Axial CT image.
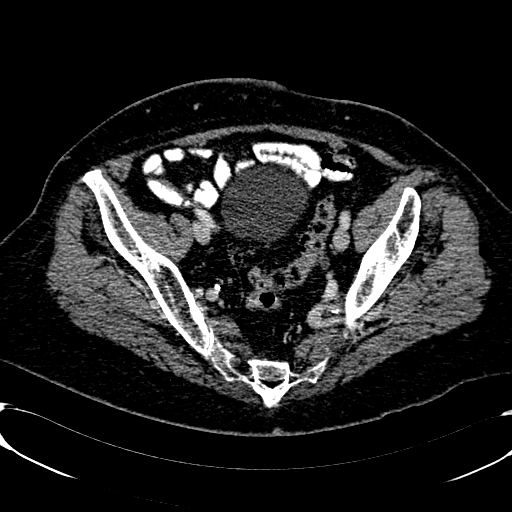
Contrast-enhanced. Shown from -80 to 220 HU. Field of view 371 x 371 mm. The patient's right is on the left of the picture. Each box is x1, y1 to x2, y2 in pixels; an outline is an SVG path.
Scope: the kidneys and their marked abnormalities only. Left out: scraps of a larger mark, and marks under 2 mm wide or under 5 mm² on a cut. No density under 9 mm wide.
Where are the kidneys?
This slice is about 11 cm below the level of the kidneys and shows no kidney.
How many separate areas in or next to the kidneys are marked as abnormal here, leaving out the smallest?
None.